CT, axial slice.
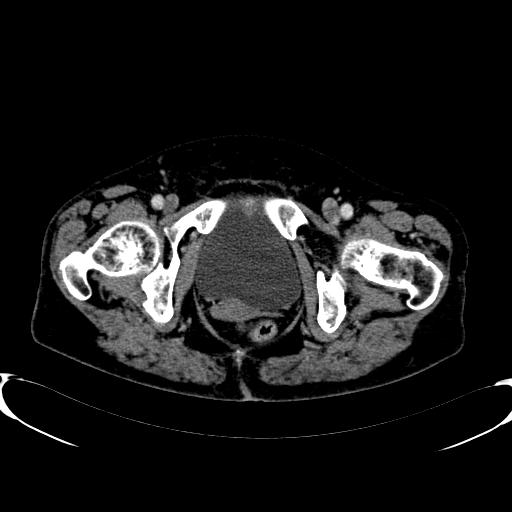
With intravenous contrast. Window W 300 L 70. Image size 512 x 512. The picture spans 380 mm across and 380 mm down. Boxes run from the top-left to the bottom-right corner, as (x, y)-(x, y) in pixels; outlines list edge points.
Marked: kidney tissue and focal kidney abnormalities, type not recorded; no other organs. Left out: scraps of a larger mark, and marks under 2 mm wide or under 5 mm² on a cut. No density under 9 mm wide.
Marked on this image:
The slice lies below the level of the kidney, by about 15 cm; no kidney tissue is cut.